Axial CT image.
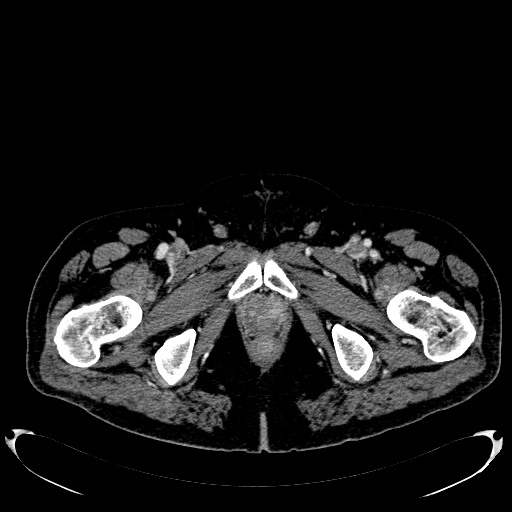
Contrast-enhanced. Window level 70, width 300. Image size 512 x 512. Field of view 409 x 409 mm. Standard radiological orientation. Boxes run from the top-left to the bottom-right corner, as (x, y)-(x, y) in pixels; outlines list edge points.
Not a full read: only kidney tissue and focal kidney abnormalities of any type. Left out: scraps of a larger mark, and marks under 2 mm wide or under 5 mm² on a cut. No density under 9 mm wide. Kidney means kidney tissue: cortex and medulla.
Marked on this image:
The slice lies below the level of the kidneys, by roughly 22 cm; no kidney tissue is cut.